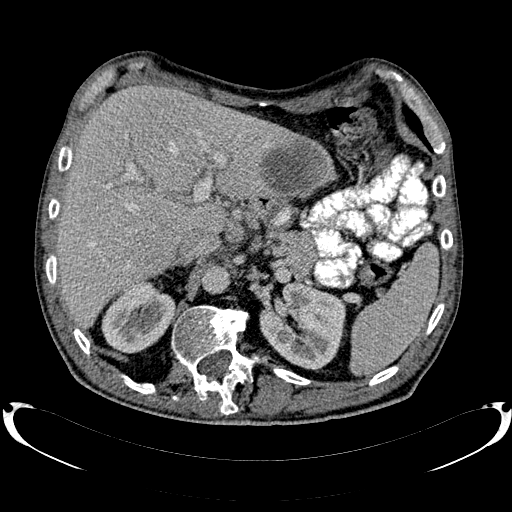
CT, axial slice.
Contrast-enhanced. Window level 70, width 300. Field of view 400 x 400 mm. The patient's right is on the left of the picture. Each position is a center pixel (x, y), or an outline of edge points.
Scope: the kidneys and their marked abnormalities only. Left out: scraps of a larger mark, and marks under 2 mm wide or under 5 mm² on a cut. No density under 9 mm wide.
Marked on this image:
Right kidney tissue: outline (143, 284) (150, 284) (157, 291) (164, 293) (172, 298) (175, 305) (174, 315) (170, 320) (168, 328) (160, 336) (159, 339) (151, 346) (133, 353) (119, 351) (118, 349) (111, 347) (108, 341) (105, 339) (104, 333) (102, 332) (104, 317) (110, 306) (115, 301) (117, 301) (120, 297) (128, 291) (130, 291) (132, 288) (135, 288) (138, 285), at the level of its upper pole. Left kidney tissue: outline (292, 283) (303, 284) (309, 288) (316, 289) (317, 291) (332, 294) (333, 296) (339, 298) (344, 305) (344, 311) (346, 312) (346, 317) (344, 318) (342, 337) (339, 341) (337, 353) (335, 354) (333, 360) (329, 364) (322, 367) (321, 369) (303, 369) (302, 367) (294, 365) (291, 362) (285, 360) (271, 347) (271, 345) (266, 340) (264, 334) (262, 333) (260, 326) (261, 311) (264, 308) (271, 307) (275, 311) (278, 311) (283, 318) (287, 319) (289, 327) (298, 337) (302, 338) (305, 334) (305, 333) (300, 328) (298, 328) (296, 321) (291, 315) (291, 309) (284, 301) (283, 289) (285, 285), cut through its interpolar region.
No focal abnormality is recorded in either kidney on this cut.